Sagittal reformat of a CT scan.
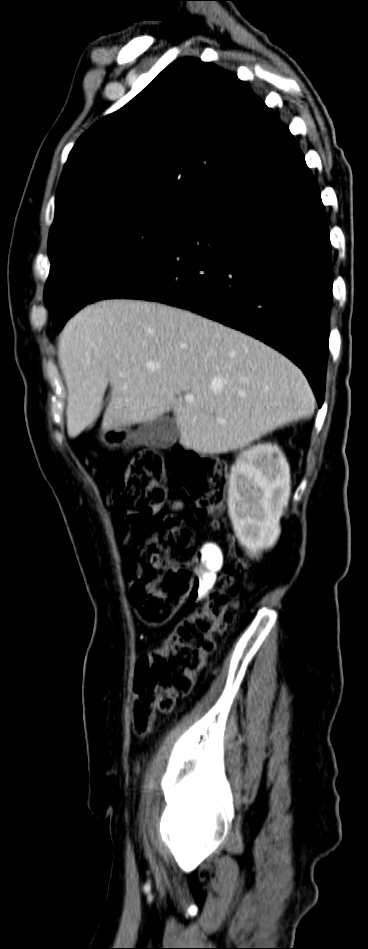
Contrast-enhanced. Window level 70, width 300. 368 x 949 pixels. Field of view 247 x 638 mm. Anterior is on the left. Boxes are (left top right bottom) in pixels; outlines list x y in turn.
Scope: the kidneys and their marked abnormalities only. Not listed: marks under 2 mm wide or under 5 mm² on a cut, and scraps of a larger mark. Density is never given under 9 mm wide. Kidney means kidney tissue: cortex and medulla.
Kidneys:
Right kidney tissue: (226 442 293 558).
Right renal focal abnormality, at (234 449 241 457); seen only at its margin on this cut.
Focal abnormality of the right kidney, posterior middle third, 0.6 x 0.5 cm, at (281 506 291 517).